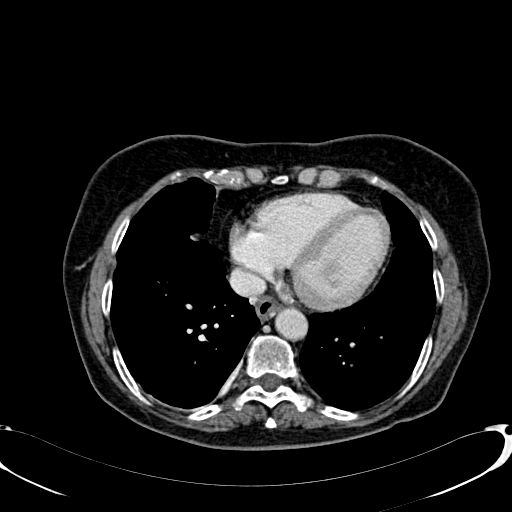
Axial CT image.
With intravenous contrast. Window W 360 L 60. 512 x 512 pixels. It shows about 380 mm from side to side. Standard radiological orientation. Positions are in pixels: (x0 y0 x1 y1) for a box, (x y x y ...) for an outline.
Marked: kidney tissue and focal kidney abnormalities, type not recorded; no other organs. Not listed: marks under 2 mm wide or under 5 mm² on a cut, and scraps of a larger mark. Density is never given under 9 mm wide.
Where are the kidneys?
This slice is roughly 7 cm above the level of the kidneys and shows no kidney.
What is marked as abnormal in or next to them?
None.